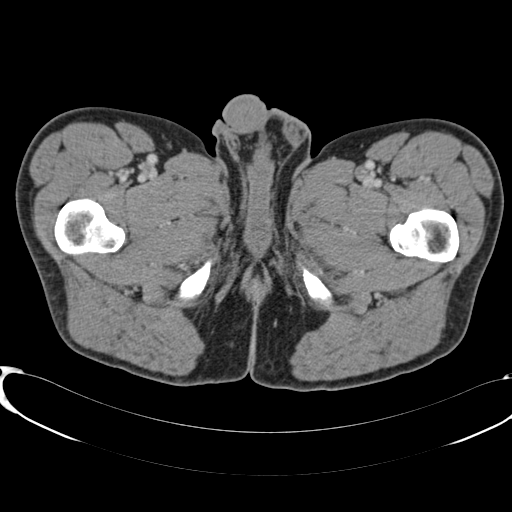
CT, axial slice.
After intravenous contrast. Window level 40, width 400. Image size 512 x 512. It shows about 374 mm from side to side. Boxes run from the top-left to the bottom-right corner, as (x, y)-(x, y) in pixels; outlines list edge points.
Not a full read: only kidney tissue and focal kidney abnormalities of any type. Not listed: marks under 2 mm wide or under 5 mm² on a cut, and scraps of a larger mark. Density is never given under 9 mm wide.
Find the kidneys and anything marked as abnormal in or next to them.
This slice is about 26 cm below the level of the kidneys and shows no kidney.